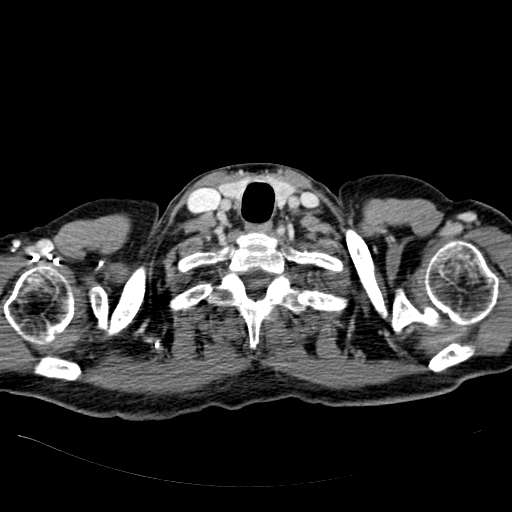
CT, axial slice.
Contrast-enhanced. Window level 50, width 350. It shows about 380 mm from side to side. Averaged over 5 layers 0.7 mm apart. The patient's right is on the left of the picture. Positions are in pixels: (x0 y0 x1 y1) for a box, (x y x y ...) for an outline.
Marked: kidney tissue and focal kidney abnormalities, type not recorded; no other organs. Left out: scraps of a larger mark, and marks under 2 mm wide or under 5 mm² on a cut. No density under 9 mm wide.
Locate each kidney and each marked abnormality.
This slice is about 27 cm above the level of the kidneys and shows no kidney.